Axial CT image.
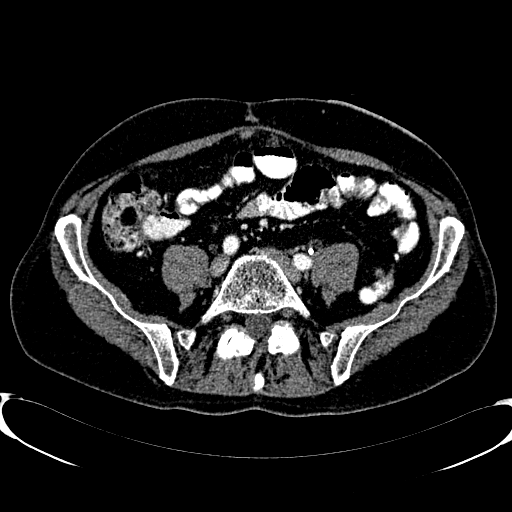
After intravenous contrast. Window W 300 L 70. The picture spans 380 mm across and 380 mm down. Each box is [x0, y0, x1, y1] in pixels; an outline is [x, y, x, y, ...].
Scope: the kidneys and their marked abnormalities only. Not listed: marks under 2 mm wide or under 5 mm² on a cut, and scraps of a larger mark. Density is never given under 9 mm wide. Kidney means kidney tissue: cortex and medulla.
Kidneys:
No kidney is on this slice, which lies about 7 cm below the level of the kidneys.